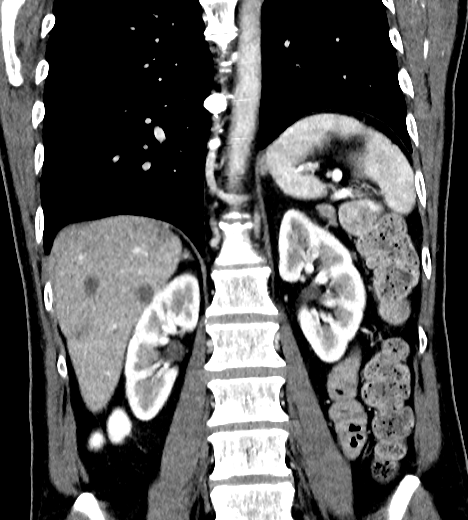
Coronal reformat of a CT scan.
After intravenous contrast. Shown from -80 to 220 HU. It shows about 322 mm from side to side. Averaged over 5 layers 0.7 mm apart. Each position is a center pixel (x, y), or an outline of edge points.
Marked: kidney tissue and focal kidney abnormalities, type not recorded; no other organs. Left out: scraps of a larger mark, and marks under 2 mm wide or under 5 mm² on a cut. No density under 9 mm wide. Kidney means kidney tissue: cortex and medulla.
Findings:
Right kidney tissue: outline (182, 274) (191, 274) (198, 281) (200, 294) (200, 310) (198, 320) (194, 329) (187, 332) (177, 326) (168, 326) (167, 333) (164, 339) (160, 340) (160, 343) (155, 350) (155, 359) (153, 361) (153, 363) (157, 366) (154, 372) (154, 374) (155, 375) (162, 367) (163, 364) (168, 362) (173, 367) (176, 368) (177, 374) (162, 408) (152, 420) (143, 421) (138, 419) (133, 413) (126, 394) (125, 363) (127, 358) (128, 346) (133, 336) (137, 320) (140, 314) (152, 300) (155, 293) (168, 284) (170, 281). Left kidney tissue: outline (289, 209) (299, 210) (317, 225) (326, 229) (339, 240) (349, 252) (352, 261) (362, 279) (365, 289) (365, 306) (363, 309) (362, 320) (355, 337) (347, 345) (342, 357) (338, 361) (333, 363) (324, 362) (315, 353) (302, 332) (300, 322) (298, 319) (298, 312) (303, 307) (306, 307) (312, 313) (313, 316) (321, 322) (325, 321) (333, 314) (333, 310) (327, 305) (331, 298) (334, 298) (336, 297) (334, 295) (328, 295) (328, 291) (330, 289) (330, 282) (324, 277) (320, 264) (316, 260) (313, 261) (310, 265) (306, 263) (305, 267) (302, 270) (300, 279) (295, 283) (288, 283) (282, 279) (279, 271) (279, 261) (281, 256) (279, 250) (279, 237) (281, 235) (283, 216).
No focal abnormality is marked in either kidney on this image.